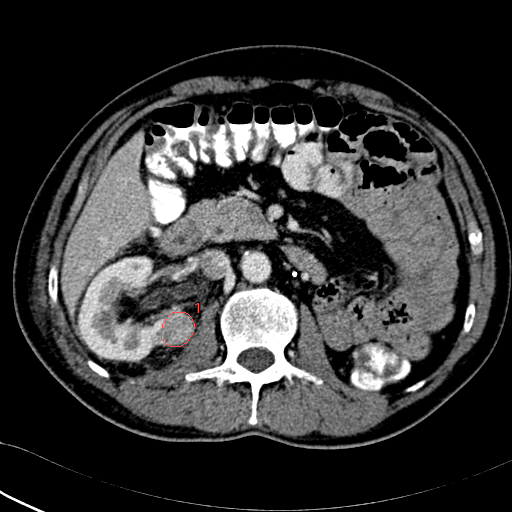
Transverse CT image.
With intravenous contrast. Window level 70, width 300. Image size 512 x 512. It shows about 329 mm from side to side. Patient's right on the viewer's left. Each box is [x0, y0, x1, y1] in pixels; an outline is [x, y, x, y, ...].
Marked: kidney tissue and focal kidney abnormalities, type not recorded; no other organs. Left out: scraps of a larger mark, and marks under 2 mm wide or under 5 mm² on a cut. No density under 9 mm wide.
Right kidney tissue: outline [134, 257, 145, 257, 149, 259, 152, 267, 151, 274, 149, 276, 149, 279, 147, 280, 146, 288, 140, 296, 125, 295, 120, 297, 120, 294, 119, 297, 113, 299, 110, 303, 110, 309, 114, 317, 128, 325, 151, 324, 154, 326, 166, 315, 167, 311, 172, 305, 181, 306, 185, 313, 176, 313, 169, 318, 164, 325, 163, 329, 163, 338, 166, 344, 159, 344, 151, 348, 149, 355, 140, 359, 138, 362, 114, 360, 98, 354, 94, 354, 95, 351, 90, 348, 85, 342, 83, 337, 81, 336, 78, 326, 78, 319, 81, 312, 81, 304, 83, 303, 83, 299, 85, 301, 85, 300, 89, 292, 89, 288, 97, 276, 117, 261]; the slice crosses its interpolar region. The left renal fossa holds no kidney.
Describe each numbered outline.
1. The right kidney has a lesion of 22 x 18 mm, medial part, attenuation near 95 HU.